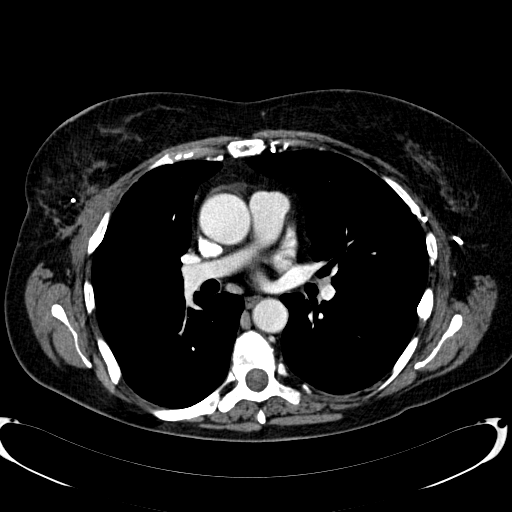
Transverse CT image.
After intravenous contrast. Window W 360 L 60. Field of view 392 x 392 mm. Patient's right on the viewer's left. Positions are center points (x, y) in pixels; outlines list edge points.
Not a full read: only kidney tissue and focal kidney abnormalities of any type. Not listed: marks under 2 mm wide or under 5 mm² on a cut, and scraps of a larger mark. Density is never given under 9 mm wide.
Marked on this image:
This slice is roughly 16 cm above the level of the kidneys and shows no kidney.